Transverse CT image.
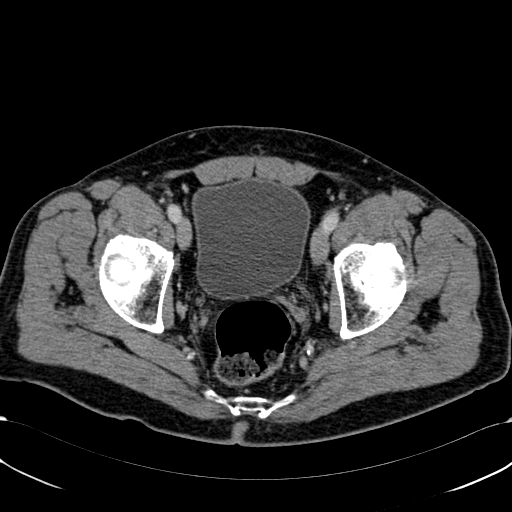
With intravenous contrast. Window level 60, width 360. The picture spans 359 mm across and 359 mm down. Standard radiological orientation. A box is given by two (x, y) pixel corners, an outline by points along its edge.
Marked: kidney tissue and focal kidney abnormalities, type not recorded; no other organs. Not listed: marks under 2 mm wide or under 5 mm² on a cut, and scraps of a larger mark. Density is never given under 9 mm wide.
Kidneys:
This slice is about 13 cm below the level of the kidneys and shows no kidney.